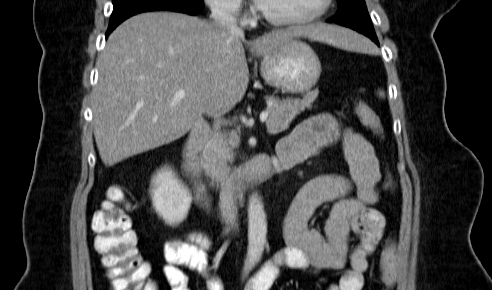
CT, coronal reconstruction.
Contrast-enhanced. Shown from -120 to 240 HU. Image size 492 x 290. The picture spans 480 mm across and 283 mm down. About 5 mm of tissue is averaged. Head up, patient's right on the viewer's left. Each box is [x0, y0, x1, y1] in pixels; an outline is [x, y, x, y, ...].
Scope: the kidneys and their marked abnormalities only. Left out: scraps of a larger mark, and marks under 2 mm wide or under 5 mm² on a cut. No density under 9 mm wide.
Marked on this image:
Right kidney tissue: outline [162, 169, 168, 170, 179, 177, 182, 183, 189, 191, 189, 207, 183, 219, 177, 223, 167, 223, 166, 220, 156, 210, 155, 204, 152, 200, 151, 181, 153, 177]. No left kidney on this image.
No focal abnormality is marked in the right kidney on this image.